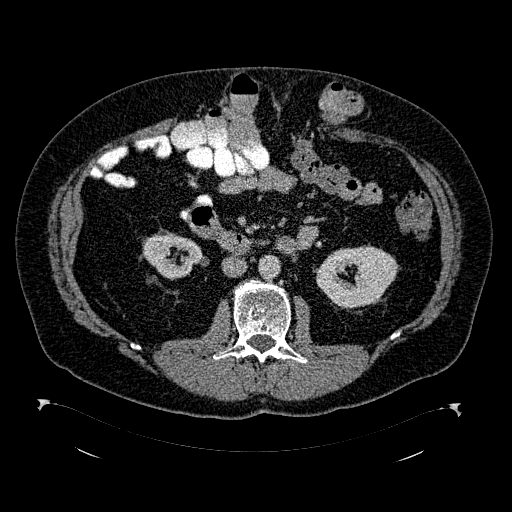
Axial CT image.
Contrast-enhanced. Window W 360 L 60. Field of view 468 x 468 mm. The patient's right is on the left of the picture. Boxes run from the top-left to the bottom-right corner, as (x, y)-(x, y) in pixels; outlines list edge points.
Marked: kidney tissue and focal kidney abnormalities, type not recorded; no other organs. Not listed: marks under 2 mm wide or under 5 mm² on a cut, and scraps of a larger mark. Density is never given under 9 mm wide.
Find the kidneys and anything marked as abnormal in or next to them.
Right kidney tissue: (141, 232)-(204, 281). The left renal parenchyma is at (315, 244)-(400, 311).
No focal abnormality is marked in either kidney on this image.